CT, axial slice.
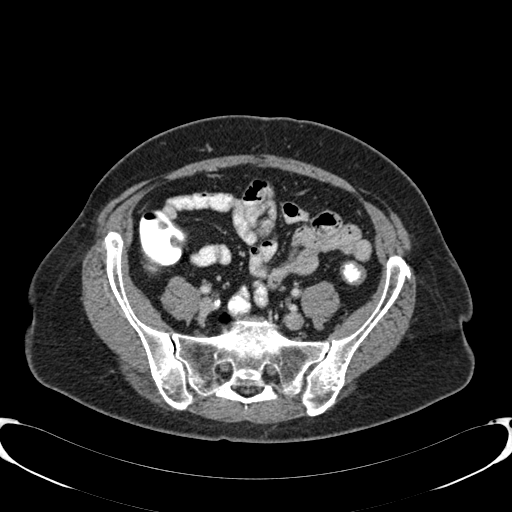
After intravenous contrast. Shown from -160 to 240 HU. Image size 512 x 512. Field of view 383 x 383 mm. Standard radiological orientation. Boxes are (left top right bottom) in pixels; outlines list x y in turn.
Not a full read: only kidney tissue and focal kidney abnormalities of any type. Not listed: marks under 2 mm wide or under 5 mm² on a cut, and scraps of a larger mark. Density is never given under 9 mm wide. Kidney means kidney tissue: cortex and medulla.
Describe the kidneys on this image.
The slice lies below the level of the kidneys, by about 6 cm; no kidney tissue is cut.